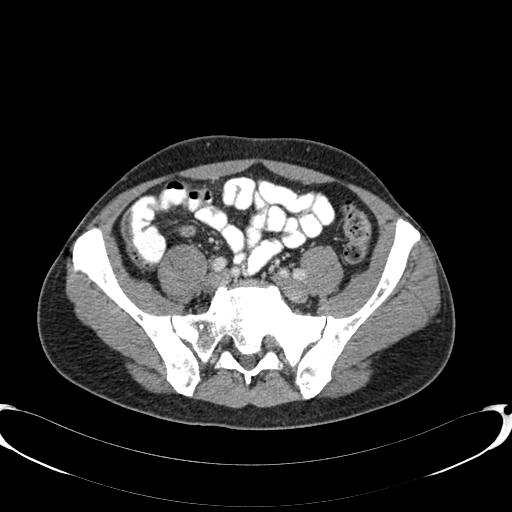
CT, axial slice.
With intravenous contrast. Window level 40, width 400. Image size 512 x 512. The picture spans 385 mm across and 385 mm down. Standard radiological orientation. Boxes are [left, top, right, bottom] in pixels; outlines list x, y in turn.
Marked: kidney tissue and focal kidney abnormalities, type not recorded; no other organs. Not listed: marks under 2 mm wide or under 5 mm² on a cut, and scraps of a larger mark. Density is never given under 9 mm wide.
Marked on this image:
No kidney is on this slice, which lies about 6 cm below the level of the kidneys.